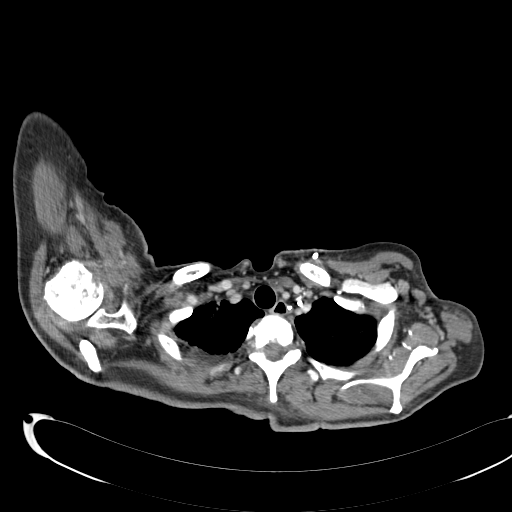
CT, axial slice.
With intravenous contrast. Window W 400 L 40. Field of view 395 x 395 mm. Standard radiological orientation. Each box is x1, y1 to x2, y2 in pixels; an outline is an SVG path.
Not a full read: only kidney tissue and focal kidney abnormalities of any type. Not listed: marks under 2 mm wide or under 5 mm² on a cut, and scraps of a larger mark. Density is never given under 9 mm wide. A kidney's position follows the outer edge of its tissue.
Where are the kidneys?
No kidney is on this slice, which lies roughly 20 cm above the level of the kidneys.
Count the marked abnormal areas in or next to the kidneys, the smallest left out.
None.